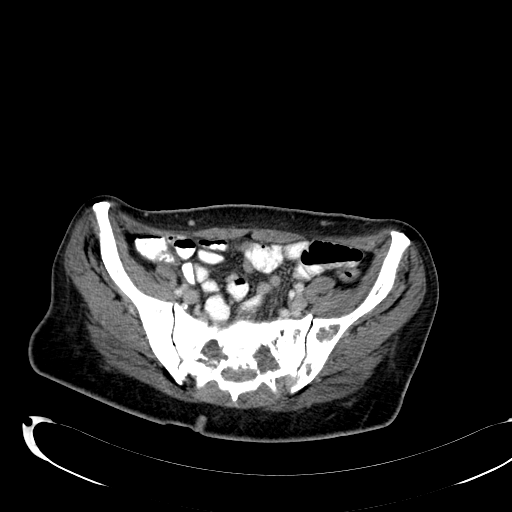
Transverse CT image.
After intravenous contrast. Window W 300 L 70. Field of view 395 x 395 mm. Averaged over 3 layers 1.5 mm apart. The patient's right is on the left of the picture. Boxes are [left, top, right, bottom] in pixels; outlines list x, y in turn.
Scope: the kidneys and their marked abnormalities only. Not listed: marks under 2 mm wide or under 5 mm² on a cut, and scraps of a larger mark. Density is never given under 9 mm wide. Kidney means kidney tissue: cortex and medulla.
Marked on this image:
No kidney is on this slice, which lies roughly 6 cm below the level of the kidneys.